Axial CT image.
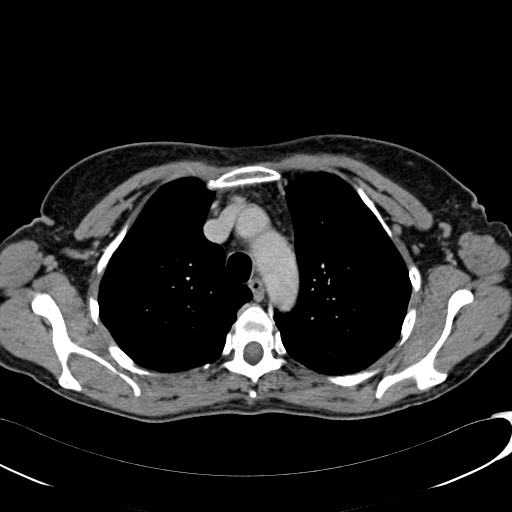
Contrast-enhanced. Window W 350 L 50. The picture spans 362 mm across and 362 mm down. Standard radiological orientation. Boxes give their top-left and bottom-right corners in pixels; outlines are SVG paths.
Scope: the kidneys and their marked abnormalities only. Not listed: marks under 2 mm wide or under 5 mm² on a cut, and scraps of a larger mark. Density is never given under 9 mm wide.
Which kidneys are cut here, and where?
The slice lies above the level of the kidneys, by about 16 cm; no kidney tissue is cut.
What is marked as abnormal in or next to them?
None.